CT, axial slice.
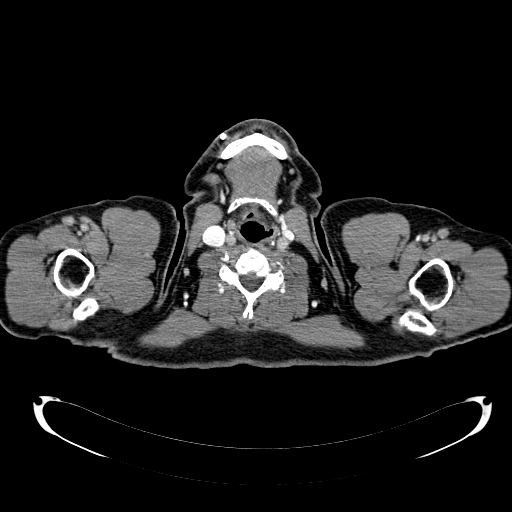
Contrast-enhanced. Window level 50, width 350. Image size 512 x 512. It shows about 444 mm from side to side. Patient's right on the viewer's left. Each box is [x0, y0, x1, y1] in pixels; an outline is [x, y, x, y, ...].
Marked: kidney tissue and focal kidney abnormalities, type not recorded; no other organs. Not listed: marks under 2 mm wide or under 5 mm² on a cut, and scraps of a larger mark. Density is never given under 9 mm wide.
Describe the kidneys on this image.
The slice lies above the level of the kidneys, by about 33 cm; no kidney tissue is cut.